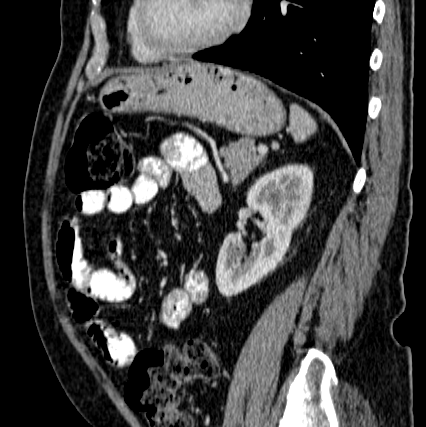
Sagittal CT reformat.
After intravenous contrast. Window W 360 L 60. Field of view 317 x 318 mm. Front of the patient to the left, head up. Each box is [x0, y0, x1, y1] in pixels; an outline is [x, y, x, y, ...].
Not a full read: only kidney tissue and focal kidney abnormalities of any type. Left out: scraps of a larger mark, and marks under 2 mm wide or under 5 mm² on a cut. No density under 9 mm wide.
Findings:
The left renal parenchyma is at [213, 161, 315, 298].
The left kidney shows no marked focal lesion here.